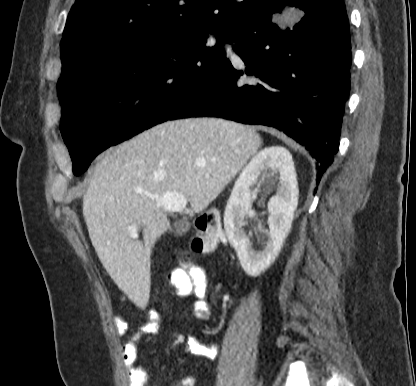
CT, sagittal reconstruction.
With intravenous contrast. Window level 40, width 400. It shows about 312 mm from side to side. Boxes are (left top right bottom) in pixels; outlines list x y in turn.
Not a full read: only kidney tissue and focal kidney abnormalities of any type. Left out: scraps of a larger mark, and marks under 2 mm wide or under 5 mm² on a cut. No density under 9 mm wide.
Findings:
Right kidney tissue: (222 144 301 278).
No focal abnormality is recorded in the right kidney on this cut.